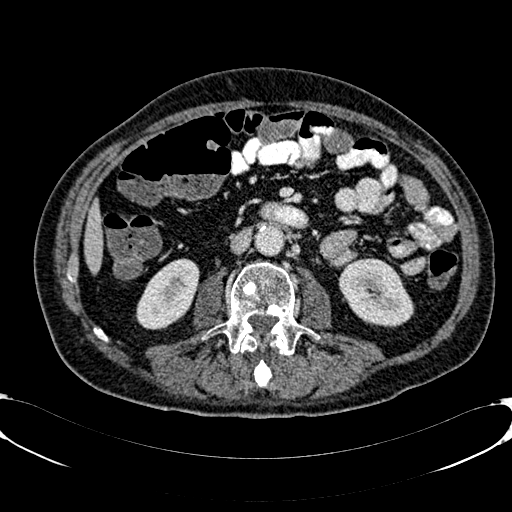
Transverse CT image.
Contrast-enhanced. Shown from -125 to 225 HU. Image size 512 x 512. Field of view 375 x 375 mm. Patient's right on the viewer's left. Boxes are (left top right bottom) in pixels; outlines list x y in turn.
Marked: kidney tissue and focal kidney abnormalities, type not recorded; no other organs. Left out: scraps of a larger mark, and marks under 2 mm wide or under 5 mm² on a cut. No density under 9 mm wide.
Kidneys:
Right kidney tissue: (134 257 201 331), at the level of its lower pole. Left kidney tissue: (337 257 415 328), cut through its lower pole.
No focal abnormality is marked in either kidney on this image.